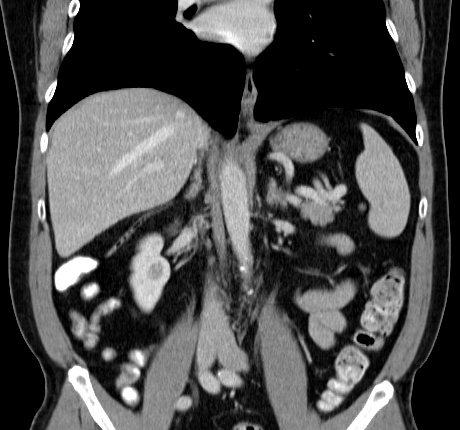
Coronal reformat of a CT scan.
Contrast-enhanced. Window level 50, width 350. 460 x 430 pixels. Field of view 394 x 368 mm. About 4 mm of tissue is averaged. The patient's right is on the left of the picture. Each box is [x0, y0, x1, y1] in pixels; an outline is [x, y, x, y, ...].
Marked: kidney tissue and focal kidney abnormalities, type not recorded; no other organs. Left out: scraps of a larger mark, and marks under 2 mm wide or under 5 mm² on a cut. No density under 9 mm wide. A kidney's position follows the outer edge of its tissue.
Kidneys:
Right kidney [129, 233, 172, 312]. No left kidney on this image.